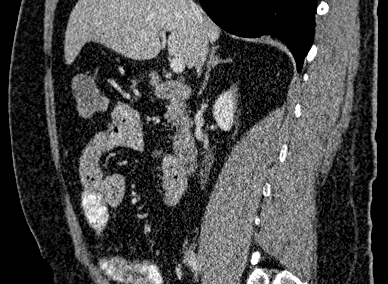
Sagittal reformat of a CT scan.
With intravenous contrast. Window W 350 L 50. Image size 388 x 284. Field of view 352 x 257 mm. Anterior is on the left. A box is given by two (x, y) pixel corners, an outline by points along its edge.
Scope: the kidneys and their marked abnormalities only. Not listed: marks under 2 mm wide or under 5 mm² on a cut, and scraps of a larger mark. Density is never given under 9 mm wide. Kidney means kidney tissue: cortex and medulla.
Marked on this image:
The right renal parenchyma is at (211, 89)-(238, 132).
No focal abnormality is marked in the right kidney on this image.